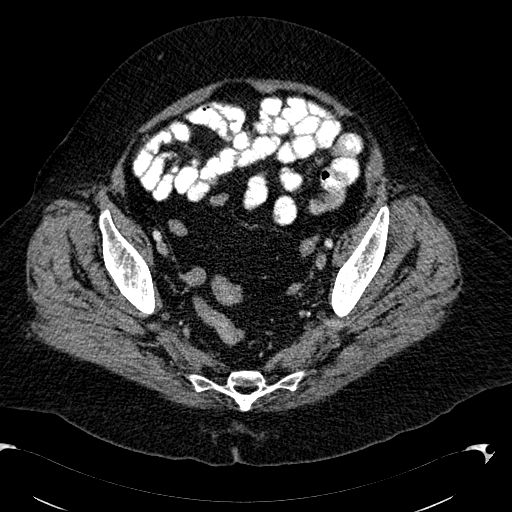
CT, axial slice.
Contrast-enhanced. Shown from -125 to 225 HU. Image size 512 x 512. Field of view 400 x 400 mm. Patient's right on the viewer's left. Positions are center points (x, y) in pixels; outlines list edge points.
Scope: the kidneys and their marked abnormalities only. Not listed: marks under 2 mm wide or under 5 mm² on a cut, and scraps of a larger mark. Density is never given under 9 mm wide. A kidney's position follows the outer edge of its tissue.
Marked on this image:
No kidney is on this slice, which lies roughly 12 cm below the level of the kidneys.